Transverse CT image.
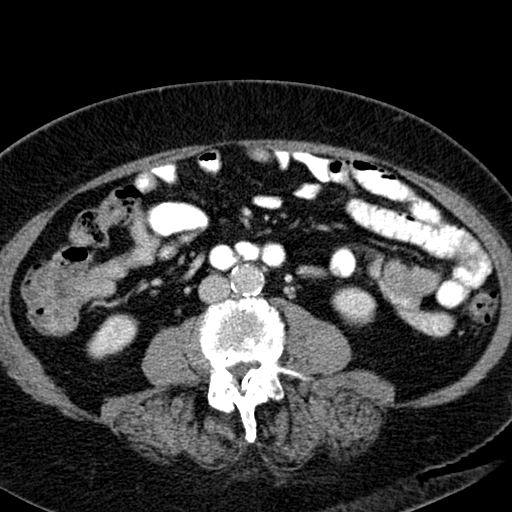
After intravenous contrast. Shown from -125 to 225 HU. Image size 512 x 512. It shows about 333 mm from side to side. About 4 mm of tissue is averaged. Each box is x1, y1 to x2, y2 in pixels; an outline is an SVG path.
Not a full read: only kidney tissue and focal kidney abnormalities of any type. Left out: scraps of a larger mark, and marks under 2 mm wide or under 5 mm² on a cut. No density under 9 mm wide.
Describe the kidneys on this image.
Right kidney tissue: outline M114 315H128L129 317L134 318L135 323L137 324V331L135 332L134 338L128 346L124 347L121 351L116 352L115 354H110L106 357L101 358L94 357L89 351V344L91 343L94 335L100 330V327L105 323V321L108 318L113 317Z, at the level of its lower pole. Left kidney tissue: outline M349 288L360 289L361 291L366 292L367 294L371 295L374 298L375 309L371 321H368L367 323H352L351 321L347 320L335 308L334 304L335 294L341 289Z, cut through its lower pole.
No focal abnormality is marked in either kidney on this image.